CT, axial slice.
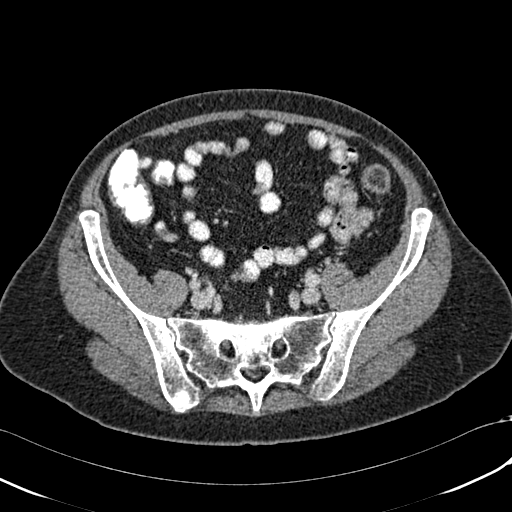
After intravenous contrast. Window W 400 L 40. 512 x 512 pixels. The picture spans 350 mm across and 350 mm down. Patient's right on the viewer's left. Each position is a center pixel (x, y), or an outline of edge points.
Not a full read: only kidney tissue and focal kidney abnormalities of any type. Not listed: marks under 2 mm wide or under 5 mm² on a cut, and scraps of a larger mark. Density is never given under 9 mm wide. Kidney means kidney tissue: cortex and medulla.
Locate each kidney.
This slice is about 7 cm below the level of the kidneys and shows no kidney.
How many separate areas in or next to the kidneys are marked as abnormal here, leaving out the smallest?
None.